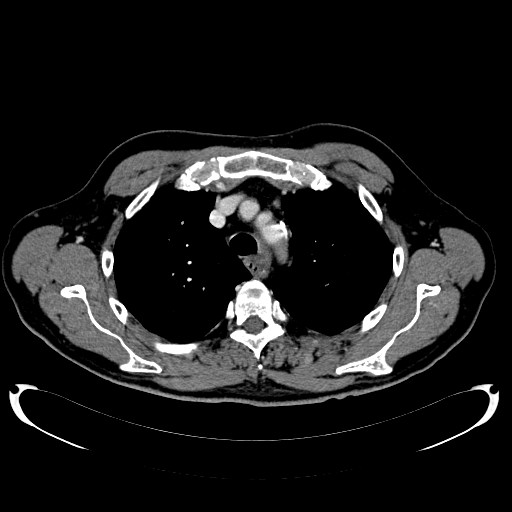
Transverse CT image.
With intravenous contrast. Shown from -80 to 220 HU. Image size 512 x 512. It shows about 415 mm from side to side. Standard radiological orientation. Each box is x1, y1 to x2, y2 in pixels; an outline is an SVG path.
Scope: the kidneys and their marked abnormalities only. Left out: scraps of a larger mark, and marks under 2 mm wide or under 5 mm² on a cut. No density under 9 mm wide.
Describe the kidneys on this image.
The slice lies above the level of the kidneys, by roughly 19 cm; no kidney tissue is cut.